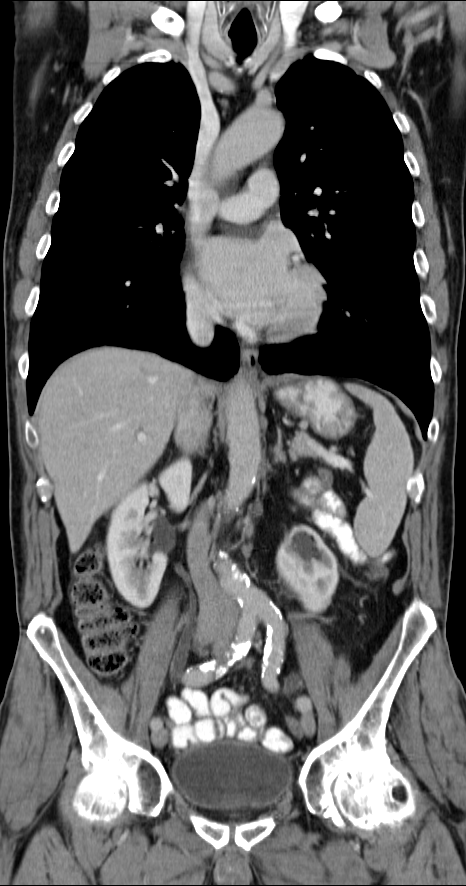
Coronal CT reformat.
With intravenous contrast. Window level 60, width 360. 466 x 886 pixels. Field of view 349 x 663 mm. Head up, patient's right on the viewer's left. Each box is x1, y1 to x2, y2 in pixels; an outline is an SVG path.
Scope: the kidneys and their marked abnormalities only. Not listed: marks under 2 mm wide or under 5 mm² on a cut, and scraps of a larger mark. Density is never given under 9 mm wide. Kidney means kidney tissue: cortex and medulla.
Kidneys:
Right kidney tissue: in two parts, outline M144 483L155 484L157 492L148 497V502L144 509L143 528L140 536L142 543L146 546L148 557H140L137 559L135 561V565L137 567L144 569L147 566L150 557L156 551H162L166 557V567L164 569L163 579L155 599L149 607L143 610H138L134 608L121 595L114 582L107 553V538L112 514L115 508L129 493Z and outline M182 459L189 460L192 468L190 484V502L183 511H176L171 507L169 497L159 483V476L164 470Z. Left kidney tissue: outline M301 525L312 528L320 535L325 544L335 556L337 561V576L339 584L334 588L333 596L329 605L326 608L317 612H312L305 609L295 599L280 571L277 560L279 547L283 539L294 528L299 527Z.
No focal abnormality is recorded in either kidney on this cut.